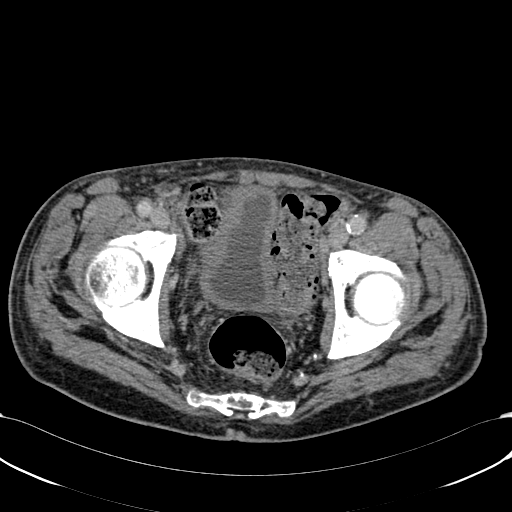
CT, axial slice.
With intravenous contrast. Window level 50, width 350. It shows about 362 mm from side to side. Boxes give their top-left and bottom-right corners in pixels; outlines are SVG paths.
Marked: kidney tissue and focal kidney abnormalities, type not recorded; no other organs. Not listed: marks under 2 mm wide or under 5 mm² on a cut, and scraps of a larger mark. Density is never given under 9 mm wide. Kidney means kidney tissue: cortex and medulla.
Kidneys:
This slice is about 14 cm below the level of the kidneys and shows no kidney.